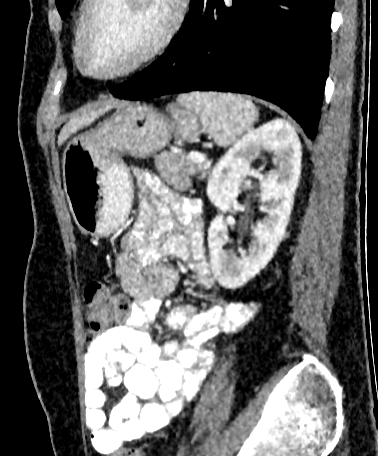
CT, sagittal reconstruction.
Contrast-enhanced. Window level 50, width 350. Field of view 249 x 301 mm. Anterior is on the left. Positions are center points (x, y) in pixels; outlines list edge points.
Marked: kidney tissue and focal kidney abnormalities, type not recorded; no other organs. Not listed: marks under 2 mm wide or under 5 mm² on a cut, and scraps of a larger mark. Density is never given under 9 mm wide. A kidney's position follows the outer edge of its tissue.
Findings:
Left kidney tissue: outline (276, 118) (287, 119) (294, 126) (299, 137) (299, 140) (302, 144) (302, 168) (300, 170) (300, 180) (297, 186) (296, 195) (294, 197) (293, 208) (291, 210) (287, 231) (284, 238) (279, 243) (273, 256) (257, 275) (239, 288) (226, 289) (222, 287) (217, 280) (215, 273) (209, 263) (208, 234) (211, 223) (218, 216) (227, 218) (227, 222) (229, 224) (229, 241) (227, 243) (226, 248) (228, 250) (238, 254) (241, 248) (247, 247) (250, 243) (250, 235) (252, 233) (253, 224) (260, 220) (263, 216) (261, 210) (261, 187) (259, 185) (259, 180) (256, 175) (262, 174) (266, 177) (274, 171) (275, 167) (271, 160) (271, 157) (268, 154) (264, 154) (255, 160) (252, 163) (251, 166) (255, 175) (243, 183) (241, 186) (240, 195) (232, 204) (229, 211) (220, 210) (209, 199) (207, 192) (208, 181) (215, 167) (234, 144) (239, 142) (244, 136) (259, 126).
No focal abnormality is marked in the left kidney on this image.